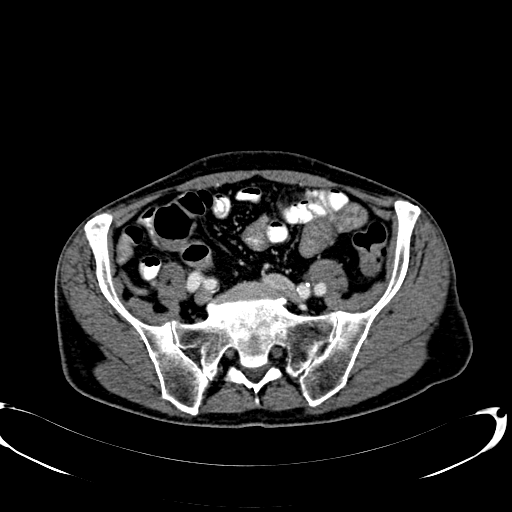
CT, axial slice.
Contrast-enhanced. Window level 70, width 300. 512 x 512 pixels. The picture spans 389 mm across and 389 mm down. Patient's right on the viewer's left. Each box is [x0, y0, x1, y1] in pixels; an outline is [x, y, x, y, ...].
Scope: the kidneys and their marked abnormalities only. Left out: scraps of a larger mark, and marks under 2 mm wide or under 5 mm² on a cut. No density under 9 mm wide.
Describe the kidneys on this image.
No kidney is on this slice, which lies about 8 cm below the level of the kidney.